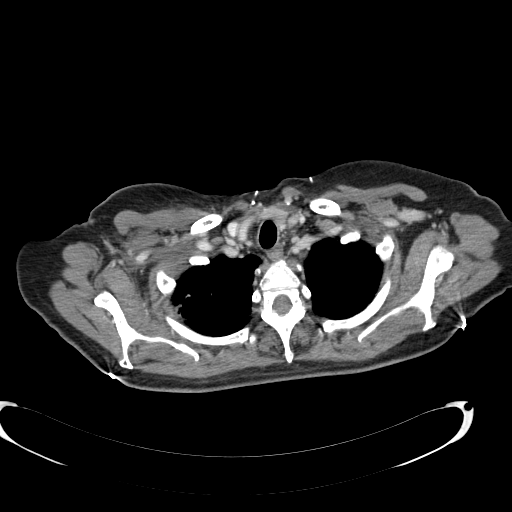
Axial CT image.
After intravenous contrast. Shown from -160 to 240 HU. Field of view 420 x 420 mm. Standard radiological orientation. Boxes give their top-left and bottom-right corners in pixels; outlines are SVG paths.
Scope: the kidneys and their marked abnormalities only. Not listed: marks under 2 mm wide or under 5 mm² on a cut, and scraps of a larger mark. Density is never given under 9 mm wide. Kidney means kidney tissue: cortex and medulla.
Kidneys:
The slice lies above the level of the kidneys, by roughly 23 cm; no kidney tissue is cut.